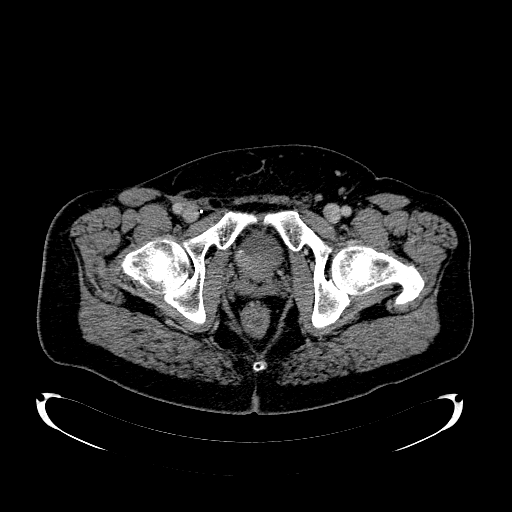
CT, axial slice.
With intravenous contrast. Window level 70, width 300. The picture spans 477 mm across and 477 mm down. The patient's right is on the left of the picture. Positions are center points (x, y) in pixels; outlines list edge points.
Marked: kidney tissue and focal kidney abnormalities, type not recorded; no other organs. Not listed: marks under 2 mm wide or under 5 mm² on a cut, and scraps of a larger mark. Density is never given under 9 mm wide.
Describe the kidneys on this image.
The slice lies below the level of the kidneys, by roughly 21 cm; no kidney tissue is cut.